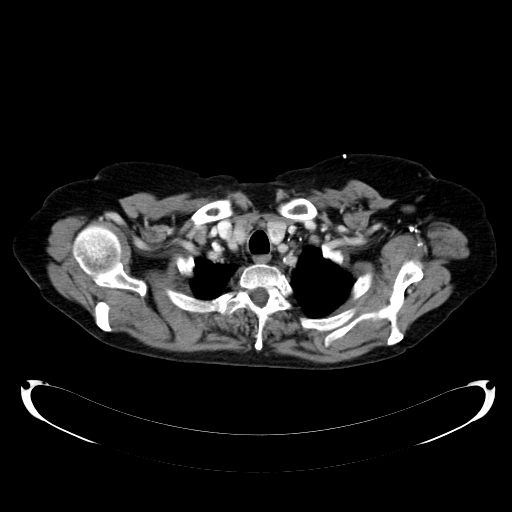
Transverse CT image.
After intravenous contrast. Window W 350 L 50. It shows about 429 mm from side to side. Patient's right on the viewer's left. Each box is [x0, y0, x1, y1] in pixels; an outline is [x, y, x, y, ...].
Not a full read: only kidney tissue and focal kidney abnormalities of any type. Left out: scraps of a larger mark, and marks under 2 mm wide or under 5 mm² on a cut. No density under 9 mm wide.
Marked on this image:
The slice lies above the level of the kidney, by roughly 22 cm; no kidney tissue is cut.